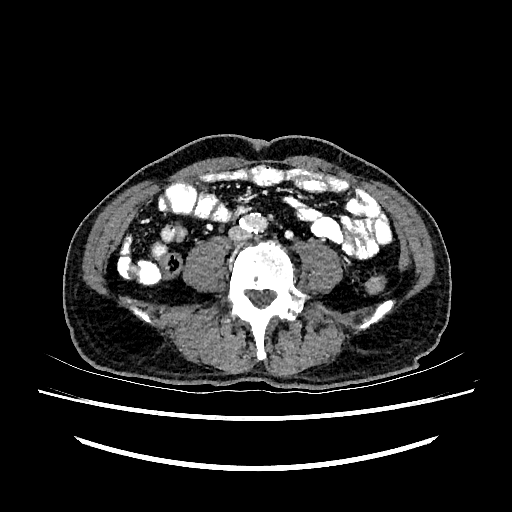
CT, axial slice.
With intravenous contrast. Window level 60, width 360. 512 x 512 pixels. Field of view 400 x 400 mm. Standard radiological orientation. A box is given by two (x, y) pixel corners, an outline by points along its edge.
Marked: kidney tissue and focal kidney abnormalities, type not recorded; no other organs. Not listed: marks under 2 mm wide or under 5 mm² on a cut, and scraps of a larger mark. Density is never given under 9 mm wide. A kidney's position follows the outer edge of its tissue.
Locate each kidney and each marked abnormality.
This slice is less than 3 cm below the level of the kidneys and shows no kidney.